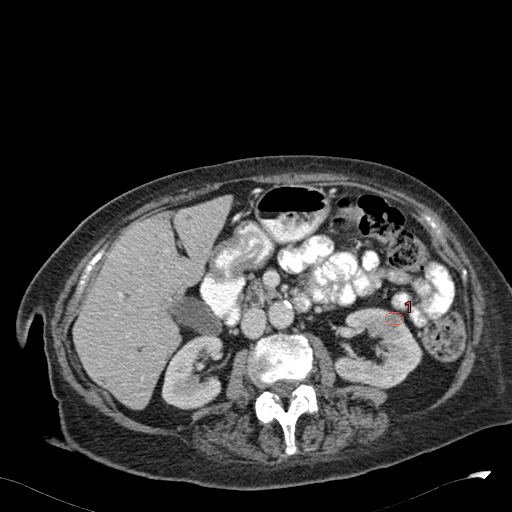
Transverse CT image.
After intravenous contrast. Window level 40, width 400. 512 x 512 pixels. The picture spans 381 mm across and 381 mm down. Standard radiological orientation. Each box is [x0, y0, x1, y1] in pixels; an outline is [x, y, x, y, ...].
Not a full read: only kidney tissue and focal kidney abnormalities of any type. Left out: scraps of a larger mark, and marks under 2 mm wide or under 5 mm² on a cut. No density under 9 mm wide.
Right kidney [160, 333, 225, 411]; the slice crosses its middle third. Left kidney tissue: outline [363, 309, 385, 309, 386, 311, 393, 313, 387, 317, 387, 320, 390, 323, 403, 322, 409, 329, 411, 335, 416, 342, 421, 347, 421, 363, 418, 368, 411, 372, 403, 382, 391, 388, 379, 388, 363, 382, 354, 382, 346, 380, 342, 378, 337, 372, 336, 362, 339, 359, 356, 359, 358, 361, 367, 361, 371, 365, 377, 366, 382, 364, 381, 362, 385, 347, 381, 344, 381, 338, 378, 335, 372, 334, 368, 329, 350, 327, 347, 324, 347, 316, 349, 314, 358, 312, 359, 310], cut through its middle third.
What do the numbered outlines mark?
1. 11 mm abnormality of the left kidney, anterior part.